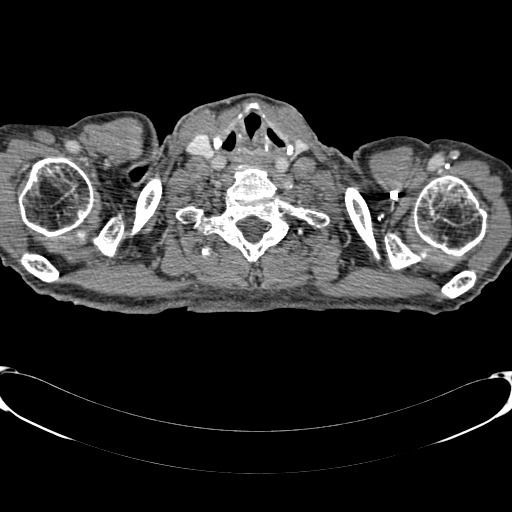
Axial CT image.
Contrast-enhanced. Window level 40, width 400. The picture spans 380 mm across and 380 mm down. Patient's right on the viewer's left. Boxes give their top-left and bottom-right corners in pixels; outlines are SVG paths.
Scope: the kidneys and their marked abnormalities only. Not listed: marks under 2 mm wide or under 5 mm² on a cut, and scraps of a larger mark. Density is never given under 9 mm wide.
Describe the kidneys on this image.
The slice lies above the level of the kidneys, by roughly 28 cm; no kidney tissue is cut.